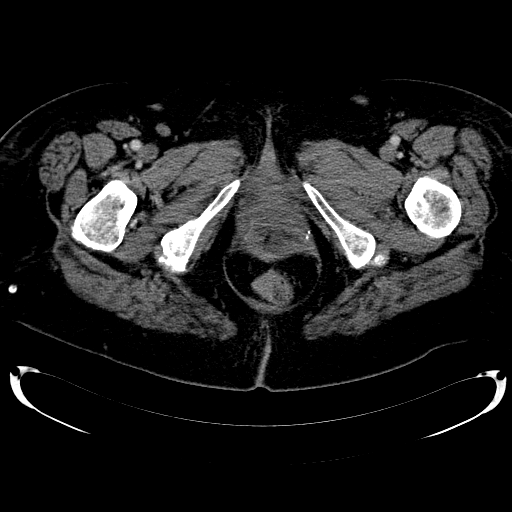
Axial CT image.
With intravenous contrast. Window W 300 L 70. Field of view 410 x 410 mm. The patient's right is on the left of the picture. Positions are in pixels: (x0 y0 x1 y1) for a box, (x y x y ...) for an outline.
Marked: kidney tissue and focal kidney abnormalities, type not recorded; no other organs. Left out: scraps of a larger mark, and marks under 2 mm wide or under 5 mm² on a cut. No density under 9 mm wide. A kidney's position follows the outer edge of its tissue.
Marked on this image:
This slice is about 20 cm below the level of the kidney and shows no kidney.